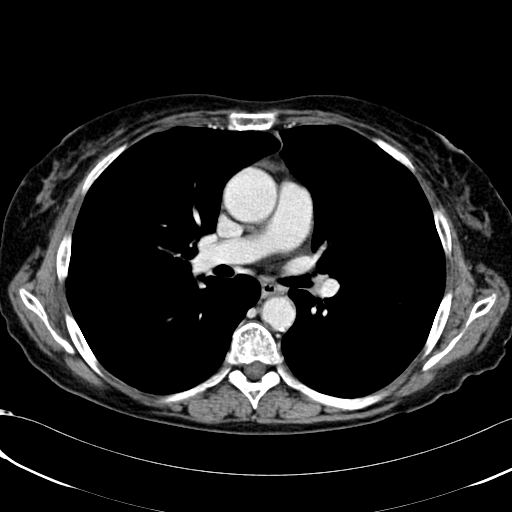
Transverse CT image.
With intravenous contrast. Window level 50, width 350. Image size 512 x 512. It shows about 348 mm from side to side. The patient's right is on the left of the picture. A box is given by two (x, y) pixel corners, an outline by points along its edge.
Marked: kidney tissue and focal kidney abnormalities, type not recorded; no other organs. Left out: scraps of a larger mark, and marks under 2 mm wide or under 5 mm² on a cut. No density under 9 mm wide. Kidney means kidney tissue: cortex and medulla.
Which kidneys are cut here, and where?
This slice is about 15 cm above the level of the kidneys and shows no kidney.
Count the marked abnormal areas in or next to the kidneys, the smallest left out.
None.